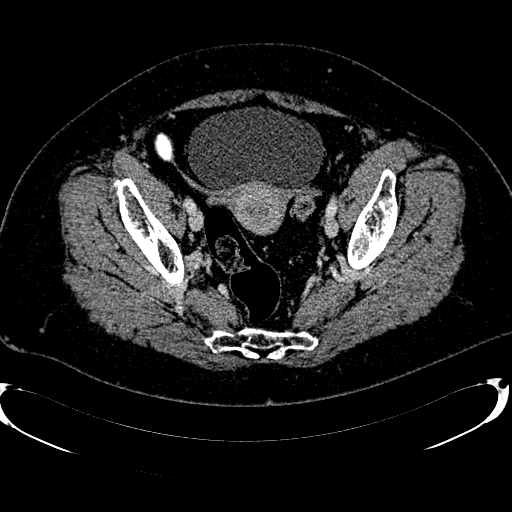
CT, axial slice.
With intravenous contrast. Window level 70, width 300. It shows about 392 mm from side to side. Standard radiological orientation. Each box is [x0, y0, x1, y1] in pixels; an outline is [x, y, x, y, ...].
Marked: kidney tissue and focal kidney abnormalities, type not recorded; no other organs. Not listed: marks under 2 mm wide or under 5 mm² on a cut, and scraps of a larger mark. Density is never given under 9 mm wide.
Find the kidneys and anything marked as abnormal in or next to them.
The slice lies below the level of the kidneys, by about 11 cm; no kidney tissue is cut.